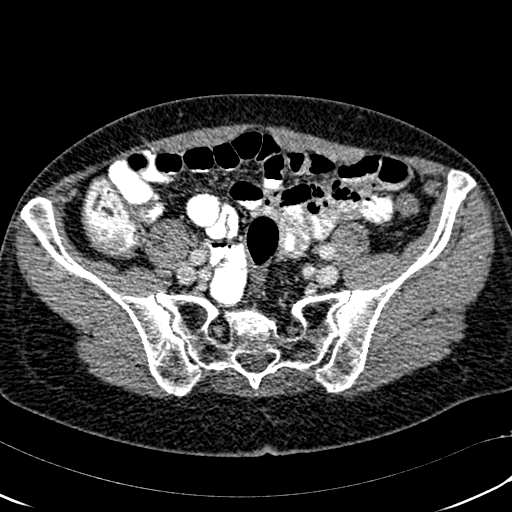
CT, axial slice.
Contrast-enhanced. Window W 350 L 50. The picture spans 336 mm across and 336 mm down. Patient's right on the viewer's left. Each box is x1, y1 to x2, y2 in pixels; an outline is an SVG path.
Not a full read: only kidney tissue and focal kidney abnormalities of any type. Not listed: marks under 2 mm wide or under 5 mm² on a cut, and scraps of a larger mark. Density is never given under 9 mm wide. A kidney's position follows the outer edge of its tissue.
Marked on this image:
This slice is roughly 8 cm below the level of the kidneys and shows no kidney.